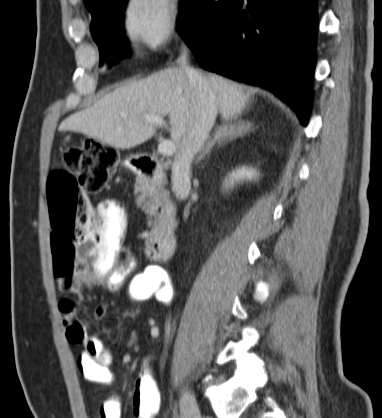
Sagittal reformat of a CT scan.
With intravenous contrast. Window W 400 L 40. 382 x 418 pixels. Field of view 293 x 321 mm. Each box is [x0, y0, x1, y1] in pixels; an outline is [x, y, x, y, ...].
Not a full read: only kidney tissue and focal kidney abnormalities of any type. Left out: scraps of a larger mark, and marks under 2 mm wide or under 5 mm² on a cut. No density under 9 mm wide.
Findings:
Right kidney tissue: outline [243, 167, 255, 170, 257, 172, 257, 177, 254, 179, 245, 179, 239, 181, 226, 190, 224, 188, 224, 183, 227, 178, 236, 169].
No focal lesion is recorded in the right kidney on this cut.